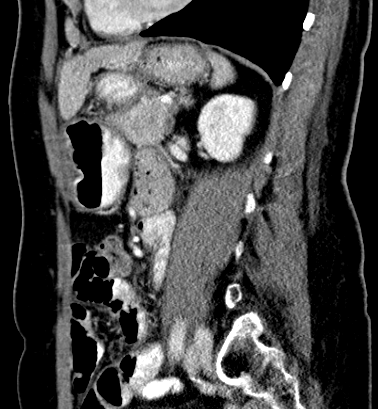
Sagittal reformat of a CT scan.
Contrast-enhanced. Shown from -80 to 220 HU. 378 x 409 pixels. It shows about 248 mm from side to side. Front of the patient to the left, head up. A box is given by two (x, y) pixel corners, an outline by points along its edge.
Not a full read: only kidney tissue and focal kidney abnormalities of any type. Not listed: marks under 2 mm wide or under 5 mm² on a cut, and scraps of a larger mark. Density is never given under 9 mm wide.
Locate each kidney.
Left kidney (196, 92)-(257, 163).
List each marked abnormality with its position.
No focal lesion is recorded in the left kidney on this cut.